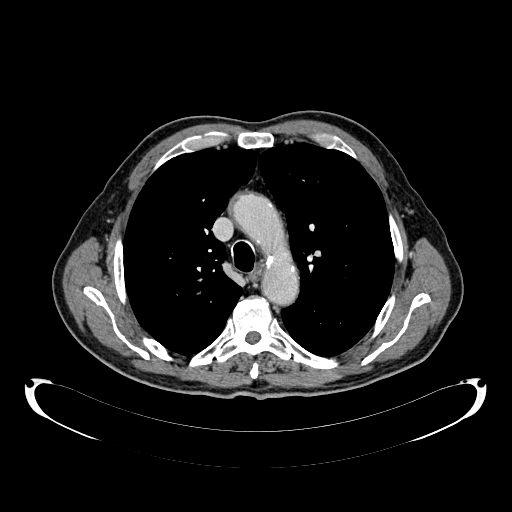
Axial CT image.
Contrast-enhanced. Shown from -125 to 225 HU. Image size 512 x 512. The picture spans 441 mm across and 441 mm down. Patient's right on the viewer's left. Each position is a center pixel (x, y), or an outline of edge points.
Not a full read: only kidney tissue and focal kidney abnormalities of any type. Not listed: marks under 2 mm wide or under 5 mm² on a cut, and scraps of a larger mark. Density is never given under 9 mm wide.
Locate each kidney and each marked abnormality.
The slice lies above the level of the kidneys, by about 18 cm; no kidney tissue is cut.